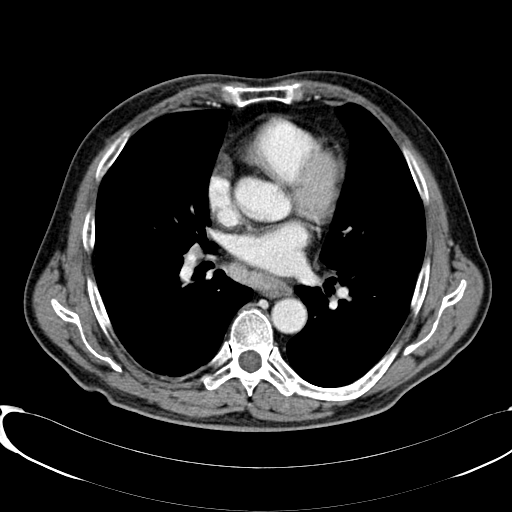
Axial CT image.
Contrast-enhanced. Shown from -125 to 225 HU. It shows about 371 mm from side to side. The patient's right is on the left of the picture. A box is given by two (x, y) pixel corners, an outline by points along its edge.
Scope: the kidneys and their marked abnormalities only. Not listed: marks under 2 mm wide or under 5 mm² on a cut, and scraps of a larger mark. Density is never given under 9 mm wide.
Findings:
No kidney is on this slice, which lies about 12 cm above the level of the kidneys.